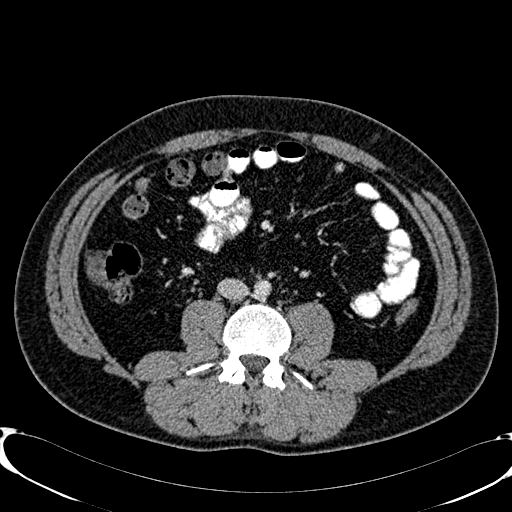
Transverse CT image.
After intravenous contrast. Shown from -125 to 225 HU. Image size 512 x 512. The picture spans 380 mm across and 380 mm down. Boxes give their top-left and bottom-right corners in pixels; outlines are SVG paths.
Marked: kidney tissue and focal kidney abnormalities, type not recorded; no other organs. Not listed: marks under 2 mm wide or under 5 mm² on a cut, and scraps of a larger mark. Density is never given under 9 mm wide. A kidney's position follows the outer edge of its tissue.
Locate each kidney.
No kidney is on this slice, which lies less than 3 cm below the level of the kidneys.
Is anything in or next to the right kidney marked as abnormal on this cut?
No.
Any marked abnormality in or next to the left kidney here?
No.